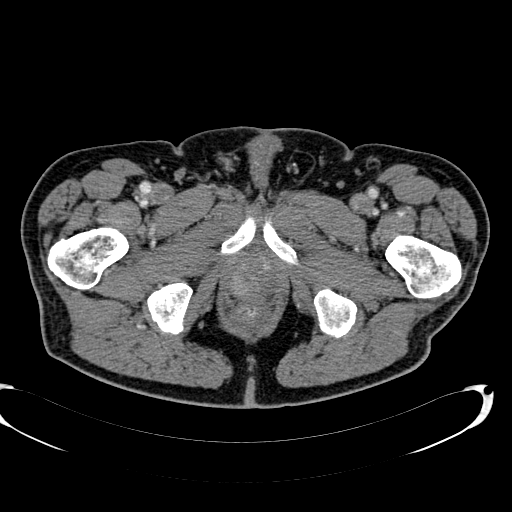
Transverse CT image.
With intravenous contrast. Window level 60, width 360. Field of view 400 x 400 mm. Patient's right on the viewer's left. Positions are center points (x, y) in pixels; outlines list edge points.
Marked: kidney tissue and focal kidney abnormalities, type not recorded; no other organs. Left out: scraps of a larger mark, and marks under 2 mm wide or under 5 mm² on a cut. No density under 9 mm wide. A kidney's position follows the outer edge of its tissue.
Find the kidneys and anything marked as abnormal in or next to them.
No kidney is on this slice, which lies about 21 cm below the level of the kidney.